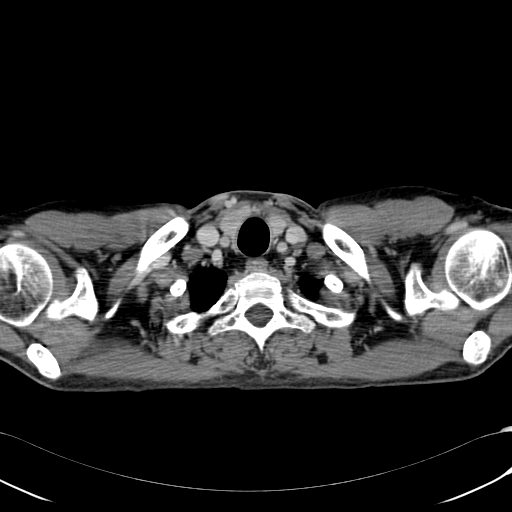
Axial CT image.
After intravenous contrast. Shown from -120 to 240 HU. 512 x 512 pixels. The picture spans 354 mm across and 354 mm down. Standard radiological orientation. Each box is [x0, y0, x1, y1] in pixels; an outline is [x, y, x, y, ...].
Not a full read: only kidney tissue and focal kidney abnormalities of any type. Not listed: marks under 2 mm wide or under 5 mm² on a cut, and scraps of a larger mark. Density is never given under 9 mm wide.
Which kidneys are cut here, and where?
This slice is roughly 30 cm above the level of the kidneys and shows no kidney.
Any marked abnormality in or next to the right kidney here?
No.
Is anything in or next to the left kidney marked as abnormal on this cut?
No.